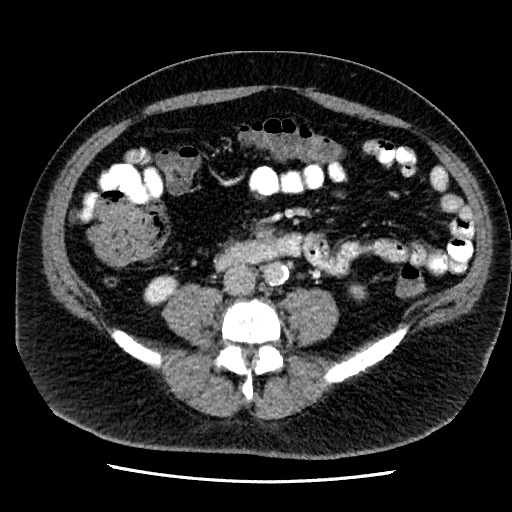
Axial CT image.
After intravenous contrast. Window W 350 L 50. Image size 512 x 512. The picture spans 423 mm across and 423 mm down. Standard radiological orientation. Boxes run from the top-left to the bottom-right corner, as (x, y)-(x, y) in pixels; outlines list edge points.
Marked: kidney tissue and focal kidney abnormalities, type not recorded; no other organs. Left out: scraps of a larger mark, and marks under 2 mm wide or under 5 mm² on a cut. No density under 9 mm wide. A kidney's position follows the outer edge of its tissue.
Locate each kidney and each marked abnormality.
Right kidney (142, 274)-(180, 307), at the level of its lower third. Left kidney (348, 281)-(369, 302); the slice crosses its lower third.
No lesion is recorded in either kidney on this cut.